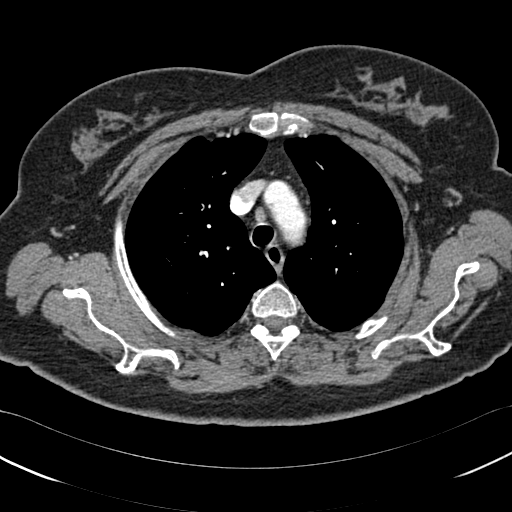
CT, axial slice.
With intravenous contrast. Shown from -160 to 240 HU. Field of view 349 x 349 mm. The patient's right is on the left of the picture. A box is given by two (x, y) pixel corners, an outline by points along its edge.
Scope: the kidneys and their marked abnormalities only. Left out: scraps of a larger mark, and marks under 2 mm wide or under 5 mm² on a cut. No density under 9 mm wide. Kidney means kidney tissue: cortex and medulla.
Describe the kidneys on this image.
This slice is roughly 17 cm above the level of the kidneys and shows no kidney.